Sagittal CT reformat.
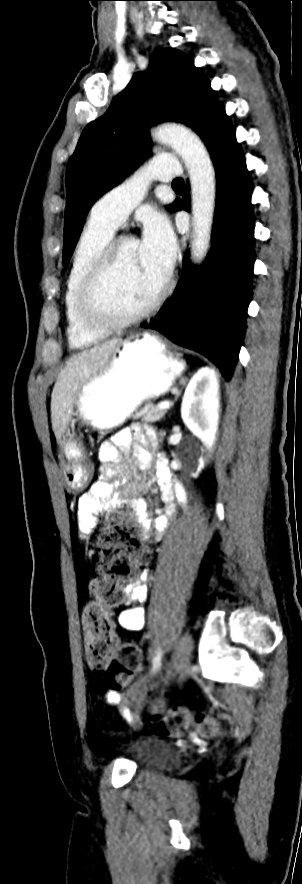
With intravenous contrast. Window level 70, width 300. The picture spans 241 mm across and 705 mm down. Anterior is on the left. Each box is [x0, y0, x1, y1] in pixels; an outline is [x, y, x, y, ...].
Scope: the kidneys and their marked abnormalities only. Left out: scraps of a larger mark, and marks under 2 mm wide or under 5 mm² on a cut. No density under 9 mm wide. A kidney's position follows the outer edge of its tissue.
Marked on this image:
Left kidney tissue: [179, 365, 222, 453].
No abnormality is recorded in the left kidney on this cut.